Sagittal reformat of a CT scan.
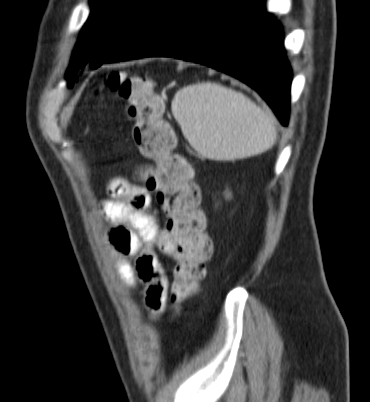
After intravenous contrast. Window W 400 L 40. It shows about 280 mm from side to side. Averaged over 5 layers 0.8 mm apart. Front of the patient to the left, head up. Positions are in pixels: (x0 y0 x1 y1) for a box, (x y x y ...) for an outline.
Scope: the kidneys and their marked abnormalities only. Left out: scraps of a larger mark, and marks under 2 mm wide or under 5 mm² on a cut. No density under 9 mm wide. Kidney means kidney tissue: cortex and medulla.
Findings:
On the left, this cut meets only the lesion; it joins the kidney tissue on other slices.
7 x 6 mm lesion of the left kidney, mid portion, at (224 189 233 200).